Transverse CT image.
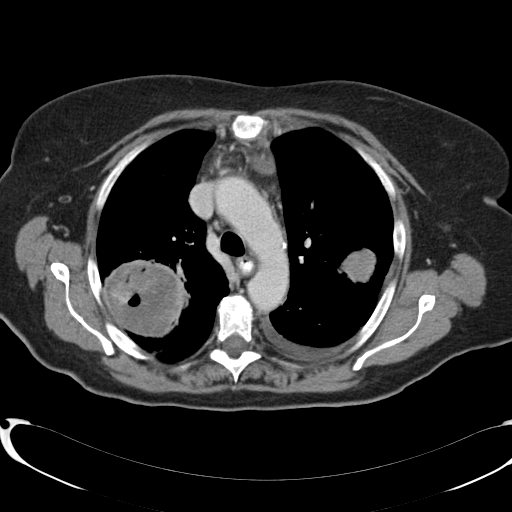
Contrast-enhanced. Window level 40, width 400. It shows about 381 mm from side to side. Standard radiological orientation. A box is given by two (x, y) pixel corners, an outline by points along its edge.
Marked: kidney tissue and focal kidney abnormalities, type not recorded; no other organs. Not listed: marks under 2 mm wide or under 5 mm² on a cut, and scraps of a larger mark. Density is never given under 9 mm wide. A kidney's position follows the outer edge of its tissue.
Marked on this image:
No kidney is on this slice, which lies roughly 17 cm above the level of the kidneys.